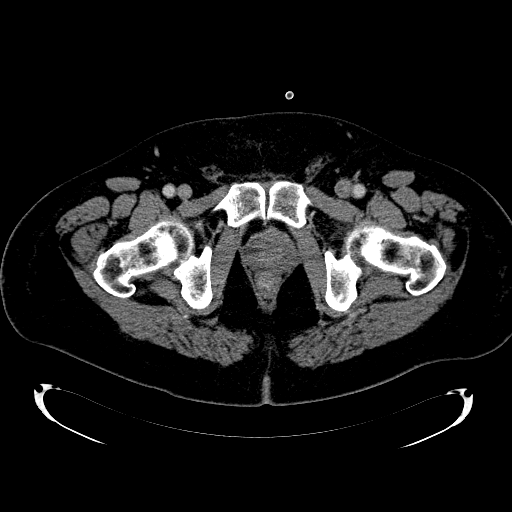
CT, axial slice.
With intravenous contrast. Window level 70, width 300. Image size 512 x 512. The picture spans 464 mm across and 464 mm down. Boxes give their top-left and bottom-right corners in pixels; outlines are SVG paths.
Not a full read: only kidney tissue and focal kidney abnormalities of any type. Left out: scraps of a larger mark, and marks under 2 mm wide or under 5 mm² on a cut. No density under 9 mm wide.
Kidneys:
This slice is about 21 cm below the level of the kidneys and shows no kidney.